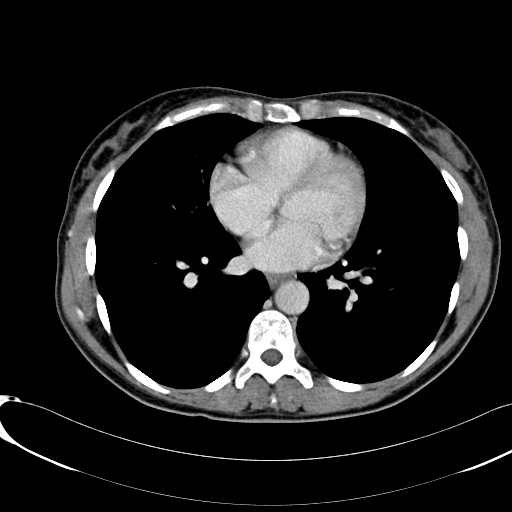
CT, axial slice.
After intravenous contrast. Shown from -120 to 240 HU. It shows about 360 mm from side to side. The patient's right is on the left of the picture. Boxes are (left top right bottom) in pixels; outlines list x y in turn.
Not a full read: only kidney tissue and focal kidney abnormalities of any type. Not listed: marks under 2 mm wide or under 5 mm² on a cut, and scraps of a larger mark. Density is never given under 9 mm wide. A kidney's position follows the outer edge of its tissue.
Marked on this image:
No kidney is on this slice, which lies roughly 8 cm above the level of the kidneys.